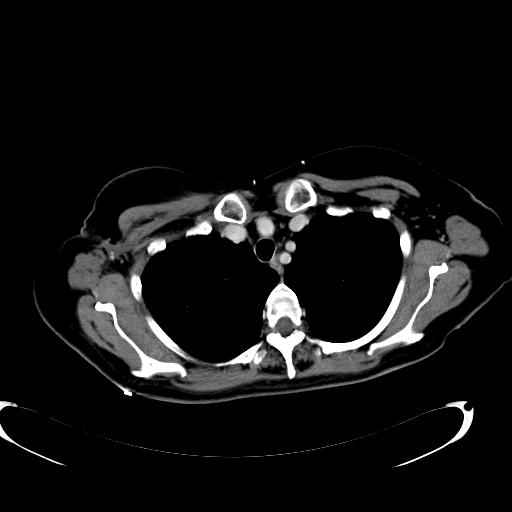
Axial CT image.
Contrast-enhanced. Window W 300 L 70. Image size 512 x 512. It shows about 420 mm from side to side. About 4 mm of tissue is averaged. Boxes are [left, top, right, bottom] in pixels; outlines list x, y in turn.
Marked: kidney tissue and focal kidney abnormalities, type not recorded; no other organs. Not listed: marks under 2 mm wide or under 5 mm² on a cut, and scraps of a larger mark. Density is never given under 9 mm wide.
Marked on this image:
No kidney is on this slice, which lies roughly 21 cm above the level of the kidneys.